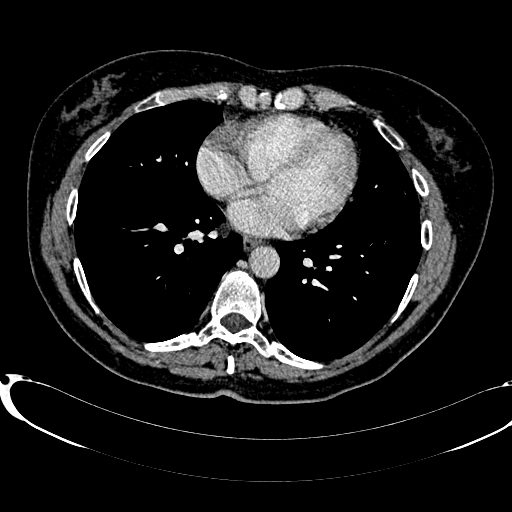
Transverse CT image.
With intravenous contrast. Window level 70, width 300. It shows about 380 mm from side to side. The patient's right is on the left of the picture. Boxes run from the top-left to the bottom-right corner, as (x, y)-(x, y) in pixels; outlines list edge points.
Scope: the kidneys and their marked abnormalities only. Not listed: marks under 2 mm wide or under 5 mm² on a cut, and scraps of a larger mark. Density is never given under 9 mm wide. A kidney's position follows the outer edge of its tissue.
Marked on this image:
The slice lies above the level of the kidneys, by about 12 cm; no kidney tissue is cut.